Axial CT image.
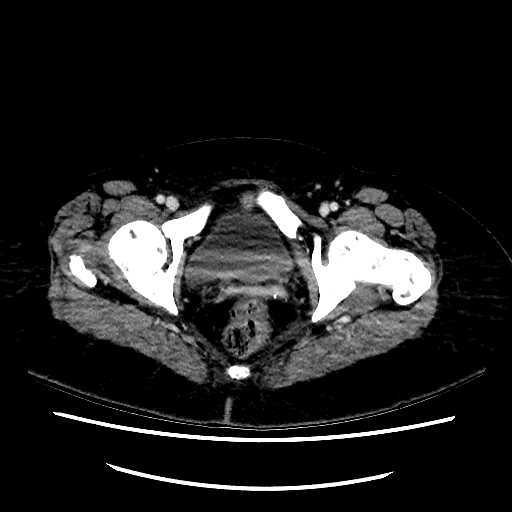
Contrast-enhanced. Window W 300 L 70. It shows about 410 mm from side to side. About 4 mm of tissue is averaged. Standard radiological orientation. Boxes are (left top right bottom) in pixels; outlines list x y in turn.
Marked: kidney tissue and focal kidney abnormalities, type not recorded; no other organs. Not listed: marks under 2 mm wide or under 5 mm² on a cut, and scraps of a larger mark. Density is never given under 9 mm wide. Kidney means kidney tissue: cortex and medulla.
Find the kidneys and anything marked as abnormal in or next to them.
No kidney is on this slice, which lies roughly 14 cm below the level of the kidneys.